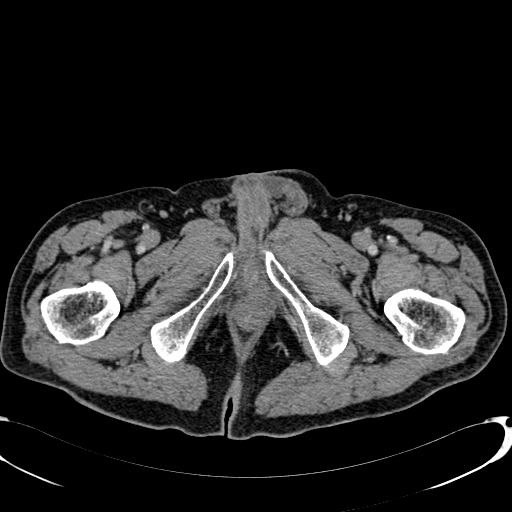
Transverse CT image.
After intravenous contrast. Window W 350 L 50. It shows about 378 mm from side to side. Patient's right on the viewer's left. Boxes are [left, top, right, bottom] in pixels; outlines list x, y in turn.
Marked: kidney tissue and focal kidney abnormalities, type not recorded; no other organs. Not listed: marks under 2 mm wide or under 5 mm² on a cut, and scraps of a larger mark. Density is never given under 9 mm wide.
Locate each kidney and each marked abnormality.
This slice is about 19 cm below the level of the kidneys and shows no kidney.